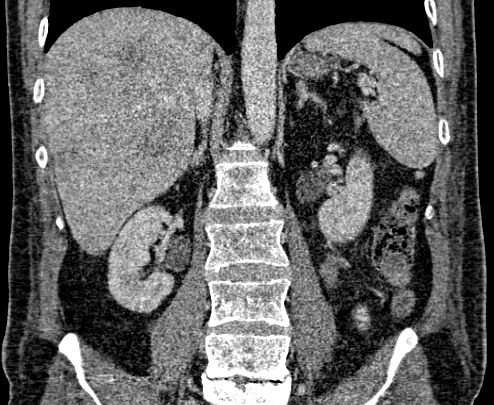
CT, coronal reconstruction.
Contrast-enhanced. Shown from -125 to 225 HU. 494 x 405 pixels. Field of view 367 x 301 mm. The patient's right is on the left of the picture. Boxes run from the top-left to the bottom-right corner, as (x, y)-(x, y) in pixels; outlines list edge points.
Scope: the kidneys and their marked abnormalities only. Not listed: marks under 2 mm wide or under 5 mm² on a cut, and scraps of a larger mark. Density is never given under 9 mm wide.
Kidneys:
Right kidney tissue: (106, 204)-(177, 315). The left renal parenchyma is at (317, 153)-(377, 242).
No focal abnormality is marked in either kidney on this image.